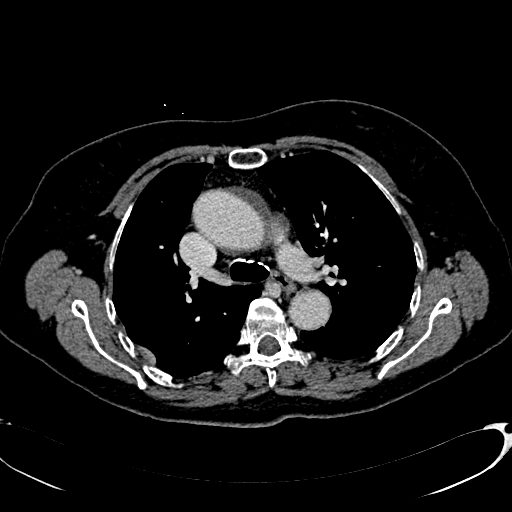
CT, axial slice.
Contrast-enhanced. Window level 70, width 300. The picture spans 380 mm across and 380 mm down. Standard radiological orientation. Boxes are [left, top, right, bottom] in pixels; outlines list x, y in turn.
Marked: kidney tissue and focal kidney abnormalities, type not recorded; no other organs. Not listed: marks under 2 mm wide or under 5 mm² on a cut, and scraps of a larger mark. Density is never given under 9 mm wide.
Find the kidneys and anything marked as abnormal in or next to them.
This slice is about 18 cm above the level of the kidneys and shows no kidney.